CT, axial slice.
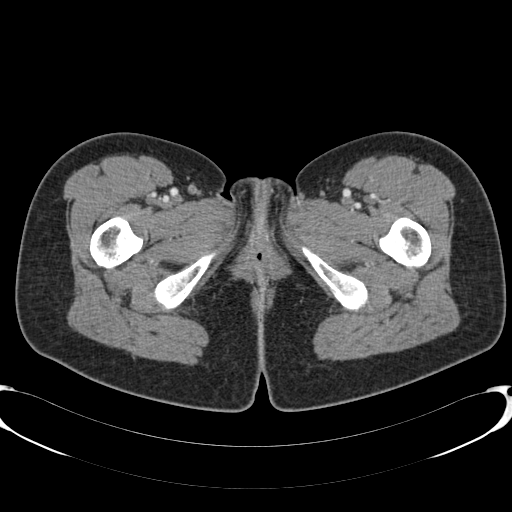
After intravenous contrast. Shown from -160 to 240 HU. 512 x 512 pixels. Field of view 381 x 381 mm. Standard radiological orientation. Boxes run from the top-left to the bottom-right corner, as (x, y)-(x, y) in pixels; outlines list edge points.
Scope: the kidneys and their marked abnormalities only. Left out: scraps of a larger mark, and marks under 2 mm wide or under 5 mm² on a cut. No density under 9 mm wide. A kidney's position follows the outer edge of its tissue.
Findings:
This slice is roughly 21 cm below the level of the kidneys and shows no kidney.